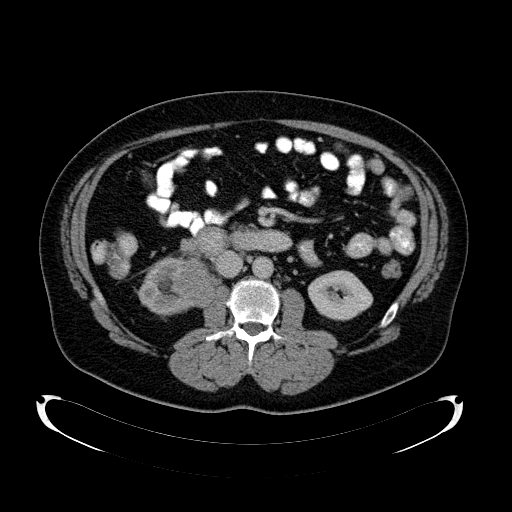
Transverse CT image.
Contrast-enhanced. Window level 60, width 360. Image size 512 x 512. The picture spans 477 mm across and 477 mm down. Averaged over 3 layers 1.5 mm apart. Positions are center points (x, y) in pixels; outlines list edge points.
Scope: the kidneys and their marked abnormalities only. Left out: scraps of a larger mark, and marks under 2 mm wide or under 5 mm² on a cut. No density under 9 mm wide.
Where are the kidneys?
Right kidney tissue: in two parts, outline (167, 258) (177, 260) (186, 259) (182, 266) (178, 266) (176, 268) (180, 269) (180, 283) (177, 286) (179, 287) (179, 291) (187, 301) (195, 304) (196, 307) (190, 306) (185, 310) (172, 314) (159, 314) (153, 311) (150, 307) (142, 304) (140, 299) (140, 288) (143, 285) (145, 278) (151, 267) and center (211, 296), at the level of its lower pole. Left kidney tissue: outline (335, 271) (347, 271) (351, 273) (369, 293) (371, 292) (373, 296) (372, 304) (370, 307) (368, 306) (356, 317) (346, 321) (335, 320) (322, 315) (315, 307) (312, 299) (309, 297) (309, 286) (311, 284) (315, 282) (319, 277) (322, 277).
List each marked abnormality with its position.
46 mm focal lesion of the right kidney, medial part, outline (188, 260) (194, 260) (204, 265) (205, 268) (210, 271) (210, 274) (213, 276) (212, 278) (217, 281) (212, 286) (212, 289) (209, 292) (211, 295) (208, 299) (206, 307) (199, 307) (187, 302) (179, 292) (179, 288) (177, 284) (180, 282) (180, 270) (176, 268) (180, 268) (180, 267) (177, 266) (181, 266) (185, 261); attenuation near 65 HU, similar to the adjacent parenchyma (65 HU).
No focal lesion is recorded in the left kidney on this cut.